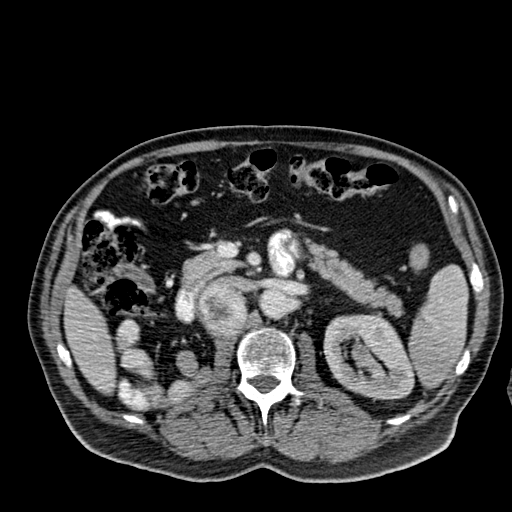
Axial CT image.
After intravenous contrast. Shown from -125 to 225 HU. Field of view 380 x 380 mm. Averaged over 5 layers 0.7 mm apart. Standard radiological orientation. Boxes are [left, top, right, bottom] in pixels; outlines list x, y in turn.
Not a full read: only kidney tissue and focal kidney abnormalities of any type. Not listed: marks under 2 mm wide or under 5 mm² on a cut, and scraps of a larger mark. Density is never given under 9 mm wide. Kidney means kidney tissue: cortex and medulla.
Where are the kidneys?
Right kidney tissue: [199, 282, 250, 337]; the outlined structure lies near the midline and may not be kidney. Left kidney tissue: [323, 313, 417, 402].
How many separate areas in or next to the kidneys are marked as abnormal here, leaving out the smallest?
None.
No focal abnormality is marked in either kidney on this image.